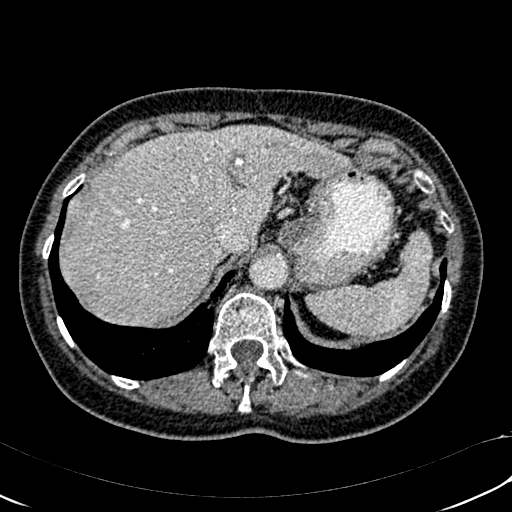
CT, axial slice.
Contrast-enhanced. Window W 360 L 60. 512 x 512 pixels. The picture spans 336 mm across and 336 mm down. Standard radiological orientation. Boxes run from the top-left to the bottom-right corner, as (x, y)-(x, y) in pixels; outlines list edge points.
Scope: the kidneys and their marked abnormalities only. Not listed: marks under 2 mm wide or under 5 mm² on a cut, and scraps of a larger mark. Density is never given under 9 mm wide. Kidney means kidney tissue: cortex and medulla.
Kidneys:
The slice lies above the level of the kidneys, by less than 3 cm; no kidney tissue is cut.